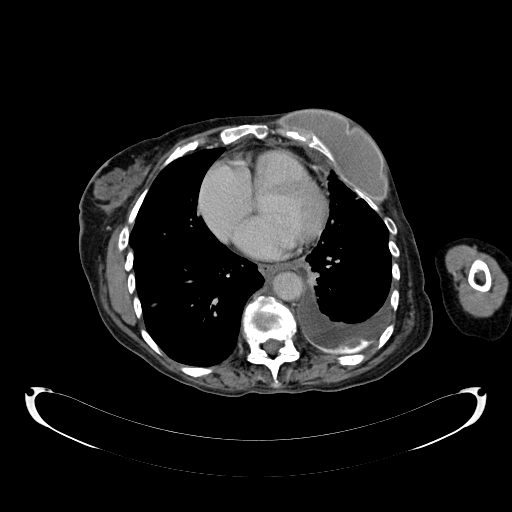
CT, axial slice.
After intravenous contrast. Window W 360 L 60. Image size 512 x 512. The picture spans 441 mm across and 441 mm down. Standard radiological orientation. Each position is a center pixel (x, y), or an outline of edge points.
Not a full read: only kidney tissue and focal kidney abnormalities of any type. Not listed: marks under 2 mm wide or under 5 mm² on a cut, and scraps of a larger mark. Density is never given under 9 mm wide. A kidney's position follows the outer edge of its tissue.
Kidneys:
The slice lies above the level of the kidneys, by roughly 6 cm; no kidney tissue is cut.